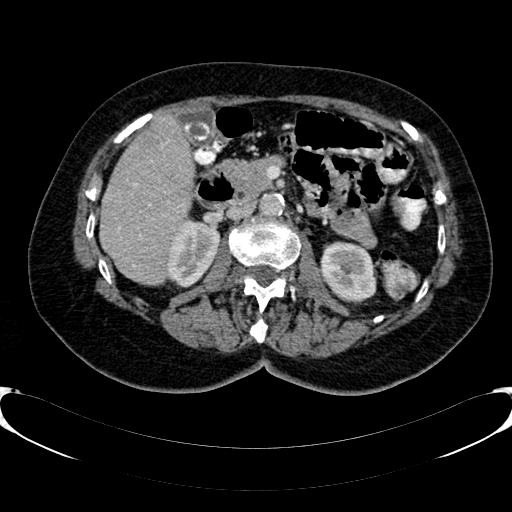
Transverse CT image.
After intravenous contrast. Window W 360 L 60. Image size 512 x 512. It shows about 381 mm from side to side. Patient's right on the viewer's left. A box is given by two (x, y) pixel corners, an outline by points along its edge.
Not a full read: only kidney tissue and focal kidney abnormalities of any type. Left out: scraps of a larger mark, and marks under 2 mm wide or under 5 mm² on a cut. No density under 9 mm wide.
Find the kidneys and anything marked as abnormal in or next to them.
Right kidney (166, 219)-(222, 288), at the level of its upper pole. Left kidney tissue: (319, 240)-(378, 303), cut through its lower pole.
No focal abnormality is recorded in either kidney on this cut.